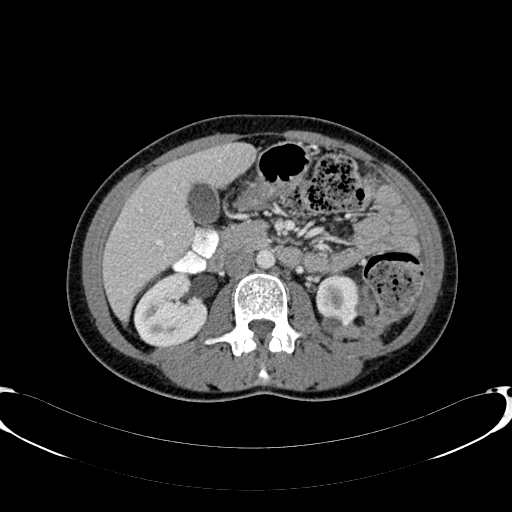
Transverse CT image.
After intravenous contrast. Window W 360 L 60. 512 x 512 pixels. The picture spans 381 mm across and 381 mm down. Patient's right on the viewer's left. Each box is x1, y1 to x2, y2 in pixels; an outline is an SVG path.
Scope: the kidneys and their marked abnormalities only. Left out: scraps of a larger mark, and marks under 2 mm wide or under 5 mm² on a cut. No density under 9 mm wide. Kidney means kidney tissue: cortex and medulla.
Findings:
Right kidney x1=132 y1=272 x2=209 y2=348, cut through its interpolar region. Left kidney tissue: outline M336 276L351 279L357 289L358 309L356 316L352 320L351 326H341V320L337 318H324L319 308L317 307L316 299L319 291V285H321L325 280Z.
4.9 x 4.1 cm lesion of the left kidney, posterolateral part, outline M362 286H366L368 288L370 294L374 299L373 316L387 321L390 326L378 338V340L363 341L364 339L360 336H353L339 339L335 338L325 330V317L341 319V326L362 327L364 325L365 322L360 315L359 310V290Z; average density 50 HU, darker than the nearby kidney tissue (about 160 HU).
No focal abnormality is marked in the right kidney on this image.